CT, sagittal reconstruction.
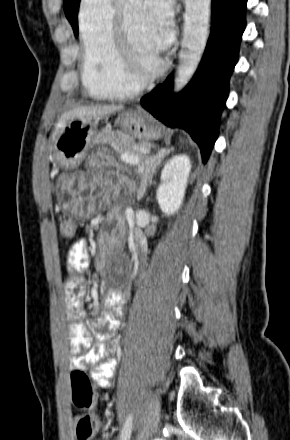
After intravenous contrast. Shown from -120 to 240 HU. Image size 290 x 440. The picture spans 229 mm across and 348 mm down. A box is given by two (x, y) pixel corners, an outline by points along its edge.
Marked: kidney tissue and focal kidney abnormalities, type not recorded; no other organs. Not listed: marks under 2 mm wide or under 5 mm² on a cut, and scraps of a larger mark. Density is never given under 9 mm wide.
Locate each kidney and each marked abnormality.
Left kidney tissue: outline (177, 156) (187, 157) (190, 160) (189, 174) (185, 181) (184, 195) (180, 207) (177, 210) (173, 211) (172, 214) (168, 214) (158, 204) (157, 194) (161, 187) (161, 180) (163, 171) (165, 170) (164, 169) (173, 157).
The left kidney shows no marked focal lesion here.